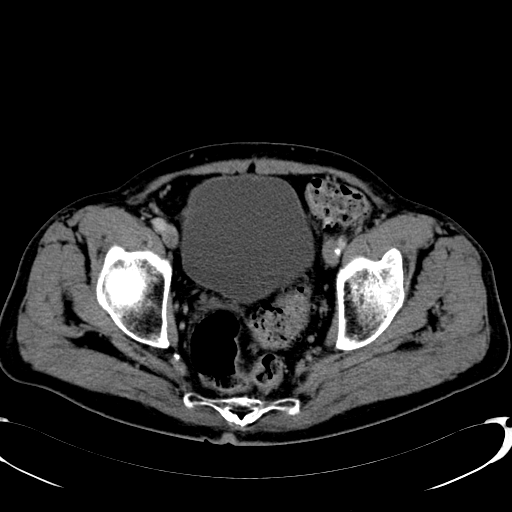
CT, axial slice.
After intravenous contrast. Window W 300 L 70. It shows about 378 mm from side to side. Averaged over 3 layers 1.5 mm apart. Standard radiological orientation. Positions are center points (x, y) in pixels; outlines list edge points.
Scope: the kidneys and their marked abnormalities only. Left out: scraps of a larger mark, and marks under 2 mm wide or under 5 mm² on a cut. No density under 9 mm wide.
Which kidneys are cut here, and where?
No kidney is on this slice, which lies roughly 11 cm below the level of the kidneys.
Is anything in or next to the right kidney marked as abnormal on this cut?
No.
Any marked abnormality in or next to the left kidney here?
No.